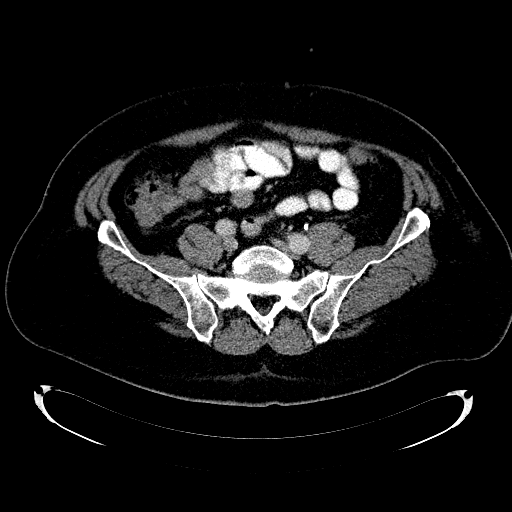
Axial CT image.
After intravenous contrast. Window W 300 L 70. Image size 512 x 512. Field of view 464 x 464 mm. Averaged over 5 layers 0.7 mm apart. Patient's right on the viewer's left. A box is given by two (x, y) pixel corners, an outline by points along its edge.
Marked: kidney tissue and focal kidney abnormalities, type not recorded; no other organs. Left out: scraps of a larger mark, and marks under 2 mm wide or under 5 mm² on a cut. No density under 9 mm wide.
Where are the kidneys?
This slice is about 8 cm below the level of the kidneys and shows no kidney.
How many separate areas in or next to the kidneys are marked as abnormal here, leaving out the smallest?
None.